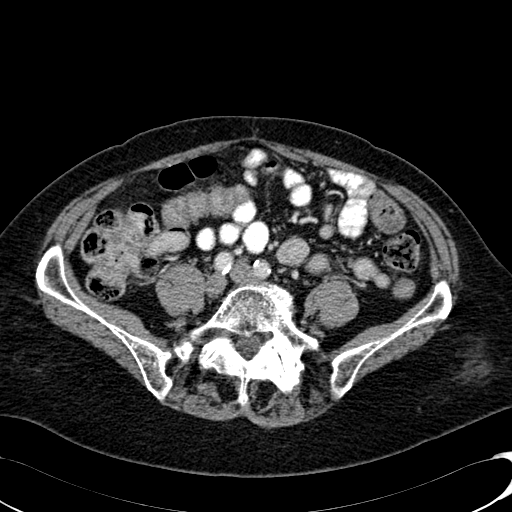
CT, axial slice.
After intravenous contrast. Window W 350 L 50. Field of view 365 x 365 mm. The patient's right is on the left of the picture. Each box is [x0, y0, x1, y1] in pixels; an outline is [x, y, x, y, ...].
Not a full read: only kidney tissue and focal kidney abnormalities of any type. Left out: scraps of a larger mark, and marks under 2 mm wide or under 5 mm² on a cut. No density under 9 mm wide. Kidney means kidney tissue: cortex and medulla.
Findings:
This slice is less than 3 cm below the level of the kidneys and shows no kidney.